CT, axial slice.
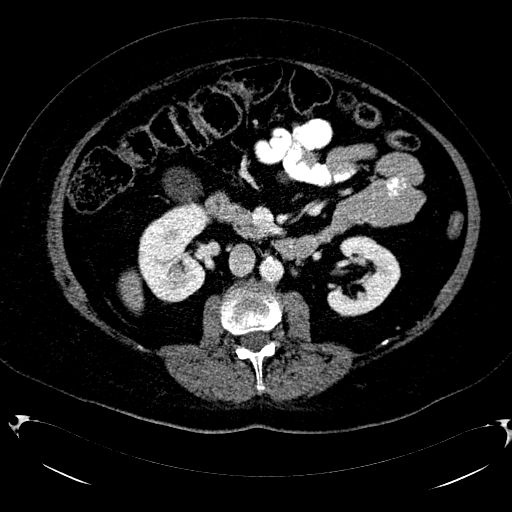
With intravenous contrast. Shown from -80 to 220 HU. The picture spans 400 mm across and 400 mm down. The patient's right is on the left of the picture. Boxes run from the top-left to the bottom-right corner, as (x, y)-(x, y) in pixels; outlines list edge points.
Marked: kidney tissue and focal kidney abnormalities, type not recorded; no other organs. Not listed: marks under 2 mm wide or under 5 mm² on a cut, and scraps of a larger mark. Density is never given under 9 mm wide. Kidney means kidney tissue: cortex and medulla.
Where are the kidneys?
Right kidney tissue: (138, 203)-(211, 304). The left renal parenchyma is at (326, 235)-(402, 317), at the level of its mid portion.
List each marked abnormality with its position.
No focal abnormality is marked in either kidney on this image.